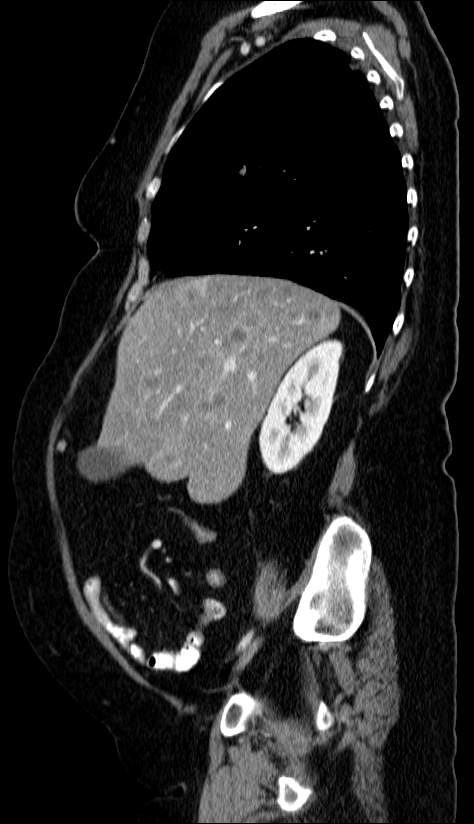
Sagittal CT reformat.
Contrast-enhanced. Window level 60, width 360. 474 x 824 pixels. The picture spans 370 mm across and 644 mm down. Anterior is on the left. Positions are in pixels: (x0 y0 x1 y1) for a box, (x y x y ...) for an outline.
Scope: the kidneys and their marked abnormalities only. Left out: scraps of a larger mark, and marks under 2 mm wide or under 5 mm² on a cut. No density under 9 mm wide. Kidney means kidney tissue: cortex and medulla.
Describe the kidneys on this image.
Right kidney tissue: outline (327 341 336 341 340 343 342 345 342 353 339 359 339 371 337 376 337 382 334 389 334 398 330 408 329 417 324 425 324 430 321 433 319 441 316 443 314 448 303 457 294 468 287 472 275 474 269 470 262 457 260 446 260 435 262 426 269 413 270 407 275 396 280 388 280 385 284 381 285 377 308 352).
No abnormality is recorded in the right kidney on this cut.